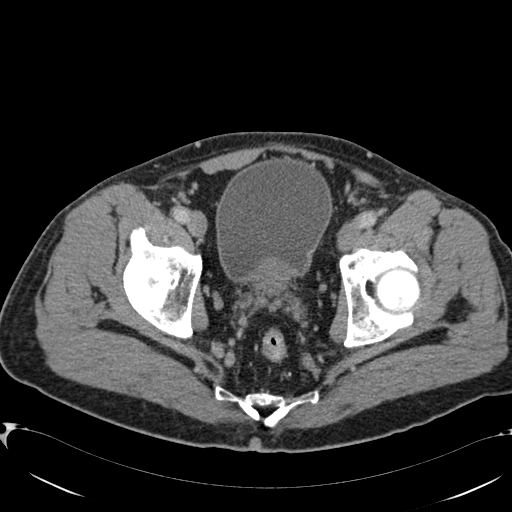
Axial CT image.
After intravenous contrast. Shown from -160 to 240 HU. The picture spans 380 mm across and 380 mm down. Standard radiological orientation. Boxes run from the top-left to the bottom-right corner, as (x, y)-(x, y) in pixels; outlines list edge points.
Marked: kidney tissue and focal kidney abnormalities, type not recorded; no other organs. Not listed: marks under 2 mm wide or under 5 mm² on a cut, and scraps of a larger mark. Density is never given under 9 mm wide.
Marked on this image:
This slice is about 16 cm below the level of the kidney and shows no kidney.